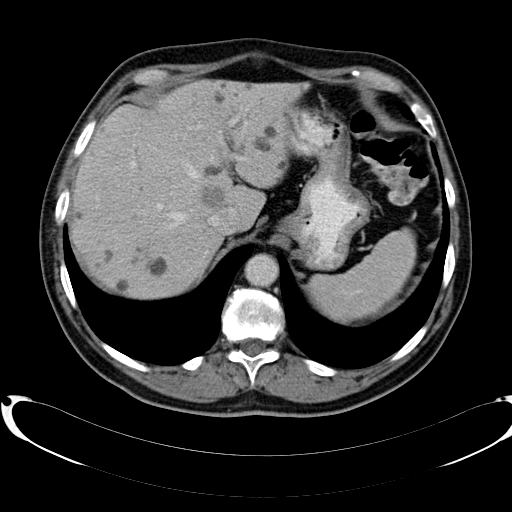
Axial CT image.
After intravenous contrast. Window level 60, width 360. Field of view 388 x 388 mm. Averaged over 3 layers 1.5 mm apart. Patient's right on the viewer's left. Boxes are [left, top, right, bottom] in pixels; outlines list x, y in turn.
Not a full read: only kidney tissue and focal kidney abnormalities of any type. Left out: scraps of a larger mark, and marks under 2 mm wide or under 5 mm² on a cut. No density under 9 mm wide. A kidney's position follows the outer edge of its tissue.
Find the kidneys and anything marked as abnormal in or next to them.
No kidney is on this slice, which lies roughly 5 cm above the level of the kidneys.